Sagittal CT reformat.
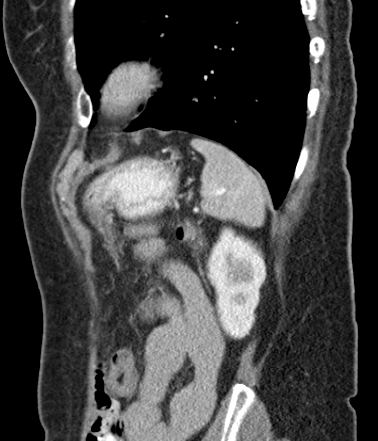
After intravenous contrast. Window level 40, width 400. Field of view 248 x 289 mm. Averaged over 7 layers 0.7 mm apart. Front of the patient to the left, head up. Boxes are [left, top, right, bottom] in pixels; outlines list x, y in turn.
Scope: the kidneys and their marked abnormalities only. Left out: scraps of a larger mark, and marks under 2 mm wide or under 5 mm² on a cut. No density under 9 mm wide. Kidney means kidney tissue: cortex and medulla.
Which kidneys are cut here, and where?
The left renal parenchyma is at [206, 226, 268, 341].
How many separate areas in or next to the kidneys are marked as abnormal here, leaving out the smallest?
None.
No abnormality is recorded in the left kidney on this cut.